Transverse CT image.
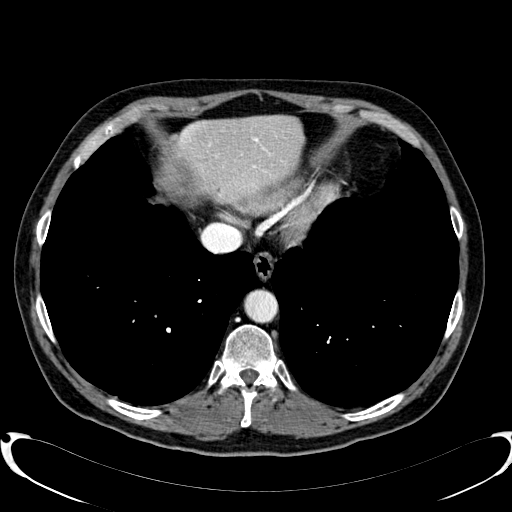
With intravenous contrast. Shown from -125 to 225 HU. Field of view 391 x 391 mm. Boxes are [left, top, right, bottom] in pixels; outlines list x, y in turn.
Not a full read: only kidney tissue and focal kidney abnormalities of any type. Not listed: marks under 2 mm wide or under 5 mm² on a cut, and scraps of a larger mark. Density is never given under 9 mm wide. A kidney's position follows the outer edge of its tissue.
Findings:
The slice lies above the level of the kidney, by about 8 cm; no kidney tissue is cut.